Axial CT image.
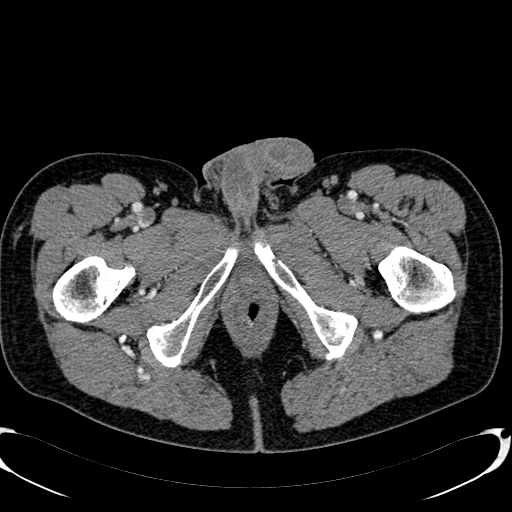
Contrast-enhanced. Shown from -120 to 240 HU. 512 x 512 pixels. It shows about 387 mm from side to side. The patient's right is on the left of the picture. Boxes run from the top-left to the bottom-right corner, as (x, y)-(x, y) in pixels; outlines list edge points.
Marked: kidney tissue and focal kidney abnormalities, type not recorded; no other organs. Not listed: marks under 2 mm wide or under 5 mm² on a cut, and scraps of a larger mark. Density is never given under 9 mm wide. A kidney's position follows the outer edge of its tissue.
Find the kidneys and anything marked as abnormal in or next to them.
This slice is about 27 cm below the level of the kidney and shows no kidney.